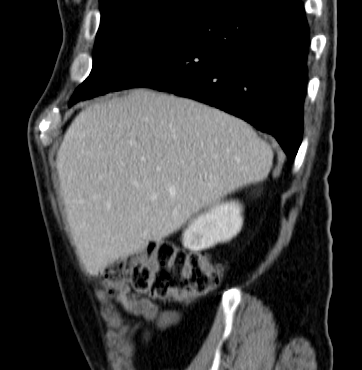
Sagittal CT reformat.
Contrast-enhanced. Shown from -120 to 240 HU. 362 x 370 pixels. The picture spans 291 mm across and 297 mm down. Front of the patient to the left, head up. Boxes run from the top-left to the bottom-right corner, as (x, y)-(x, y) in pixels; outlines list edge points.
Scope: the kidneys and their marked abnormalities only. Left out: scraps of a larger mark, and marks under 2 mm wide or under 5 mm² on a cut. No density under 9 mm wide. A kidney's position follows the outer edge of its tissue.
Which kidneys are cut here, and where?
The right renal parenchyma is at (179, 200)-(245, 252).
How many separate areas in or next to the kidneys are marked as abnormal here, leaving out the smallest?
None to list on this cut.